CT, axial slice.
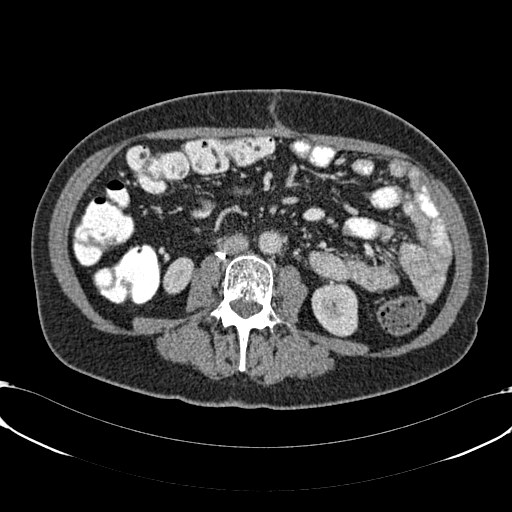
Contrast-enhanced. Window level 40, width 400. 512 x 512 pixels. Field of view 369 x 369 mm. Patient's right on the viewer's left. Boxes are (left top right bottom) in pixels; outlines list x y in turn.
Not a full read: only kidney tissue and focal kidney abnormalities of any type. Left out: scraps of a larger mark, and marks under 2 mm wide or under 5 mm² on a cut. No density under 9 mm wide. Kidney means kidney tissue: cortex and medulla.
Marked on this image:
Right kidney tissue: outline (179 258 188 258 193 263 193 270 190 277 190 280 186 287 179 293 173 295 166 295 163 285 164 276 170 265), cut through its lower third. Left kidney tissue: outline (326 285 345 285 352 289 358 306 358 328 353 334 347 336 335 335 327 331 315 317 311 306 312 295 317 288); the slice crosses its lower third.
No lesion is recorded in either kidney on this cut.